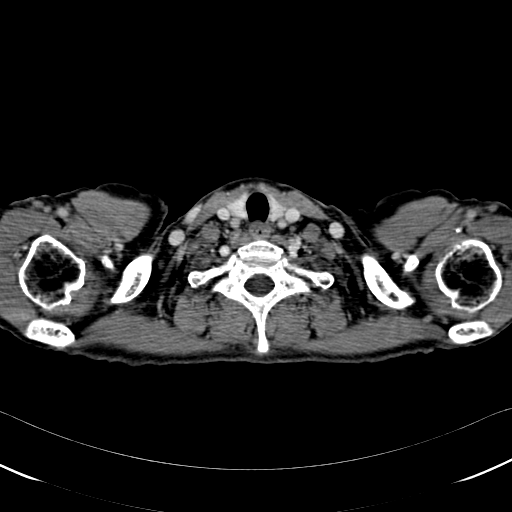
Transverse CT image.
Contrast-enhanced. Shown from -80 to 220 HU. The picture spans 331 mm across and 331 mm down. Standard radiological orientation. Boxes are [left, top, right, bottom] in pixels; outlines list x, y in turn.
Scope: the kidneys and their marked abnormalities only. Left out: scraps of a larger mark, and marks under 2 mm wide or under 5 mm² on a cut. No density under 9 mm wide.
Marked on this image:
This slice is roughly 25 cm above the level of the kidneys and shows no kidney.